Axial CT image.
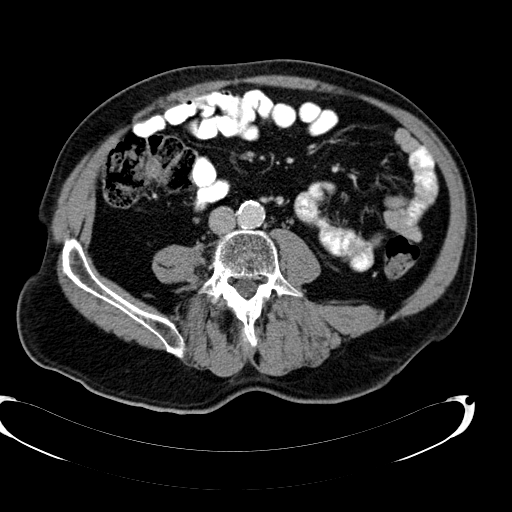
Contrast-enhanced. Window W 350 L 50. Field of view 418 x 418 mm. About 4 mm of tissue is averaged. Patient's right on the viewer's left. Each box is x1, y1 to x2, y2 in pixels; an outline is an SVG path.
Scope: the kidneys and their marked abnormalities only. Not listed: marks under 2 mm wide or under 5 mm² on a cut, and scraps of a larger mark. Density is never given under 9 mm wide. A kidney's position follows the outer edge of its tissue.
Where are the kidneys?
No kidney is on this slice, which lies less than 3 cm below the level of the kidneys.
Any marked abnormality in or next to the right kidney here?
No.
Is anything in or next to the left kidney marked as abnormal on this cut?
No.